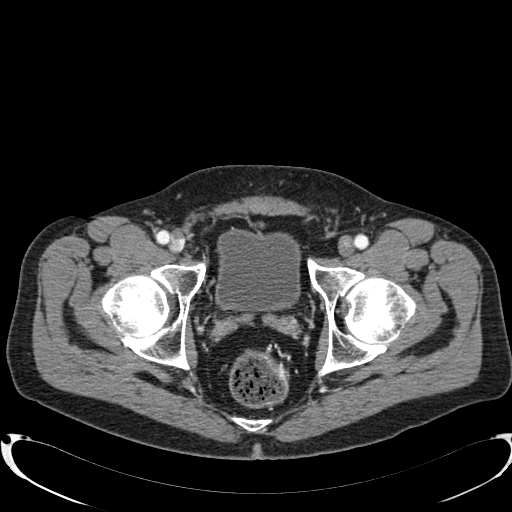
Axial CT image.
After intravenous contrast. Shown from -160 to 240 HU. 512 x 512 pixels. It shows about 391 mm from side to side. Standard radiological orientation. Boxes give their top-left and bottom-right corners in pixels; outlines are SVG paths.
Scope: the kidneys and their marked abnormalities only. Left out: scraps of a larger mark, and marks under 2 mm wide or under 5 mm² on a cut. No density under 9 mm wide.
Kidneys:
No kidney is on this slice, which lies about 15 cm below the level of the kidney.